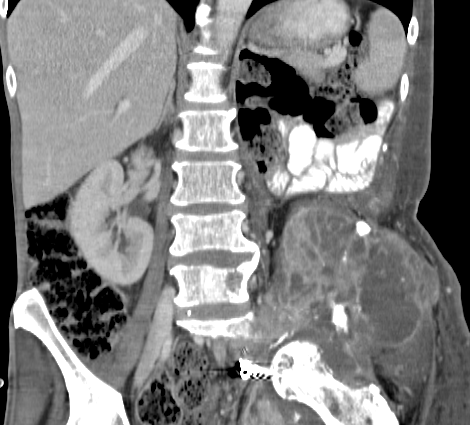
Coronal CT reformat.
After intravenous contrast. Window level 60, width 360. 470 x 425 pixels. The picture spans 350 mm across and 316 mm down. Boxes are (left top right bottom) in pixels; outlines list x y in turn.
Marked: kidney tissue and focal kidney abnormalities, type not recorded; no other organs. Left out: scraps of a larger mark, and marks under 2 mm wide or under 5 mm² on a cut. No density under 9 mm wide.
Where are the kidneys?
Right kidney tissue: in two parts, outline (107 161 115 161 119 163 123 170 124 178 122 183 123 193 119 201 120 209 115 212 109 212 107 214 107 227 109 228 111 226 113 216 120 216 124 213 130 216 140 218 151 226 153 230 152 254 149 263 141 278 130 284 115 284 109 280 102 278 90 264 77 244 74 238 74 231 72 227 72 208 81 187 97 165) and outline (144 149 150 151 152 153 152 157 150 159 149 166 144 171 140 171 134 165 133 159 135 153). The left kidney is not seen on this cut.
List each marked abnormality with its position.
No focal abnormality is marked in the right kidney on this image.